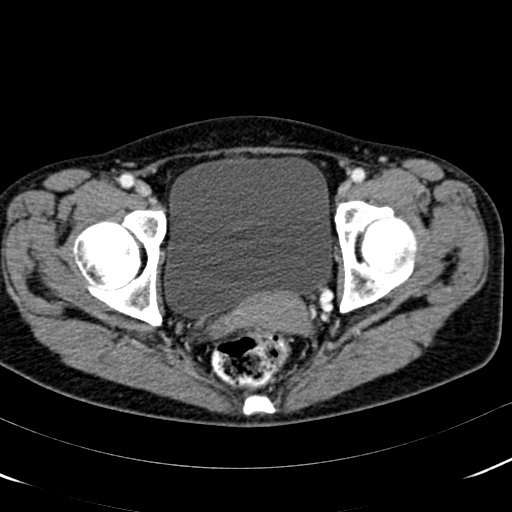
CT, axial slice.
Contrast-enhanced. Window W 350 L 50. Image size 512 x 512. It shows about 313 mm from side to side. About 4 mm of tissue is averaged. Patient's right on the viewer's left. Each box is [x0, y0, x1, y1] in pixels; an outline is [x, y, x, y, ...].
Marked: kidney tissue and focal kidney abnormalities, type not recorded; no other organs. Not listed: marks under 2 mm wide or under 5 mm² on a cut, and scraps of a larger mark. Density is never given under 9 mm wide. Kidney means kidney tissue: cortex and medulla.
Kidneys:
The slice lies below the level of the kidneys, by roughly 16 cm; no kidney tissue is cut.